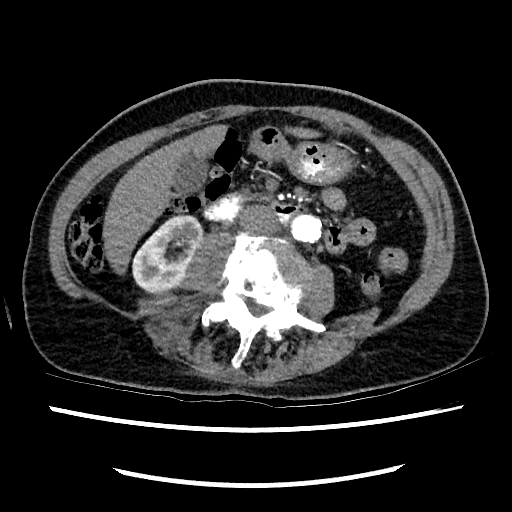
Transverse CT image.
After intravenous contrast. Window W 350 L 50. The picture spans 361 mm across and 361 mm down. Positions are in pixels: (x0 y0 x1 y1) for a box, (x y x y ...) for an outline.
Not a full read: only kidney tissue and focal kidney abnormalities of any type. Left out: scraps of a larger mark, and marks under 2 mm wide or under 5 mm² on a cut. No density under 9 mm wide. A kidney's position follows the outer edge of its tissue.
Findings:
The right renal parenchyma is at (131 214 205 295). The left kidney is not seen on this cut.
No focal lesion is recorded in the right kidney on this cut.